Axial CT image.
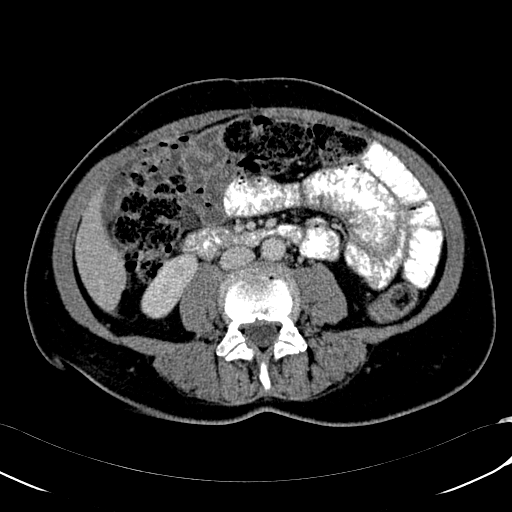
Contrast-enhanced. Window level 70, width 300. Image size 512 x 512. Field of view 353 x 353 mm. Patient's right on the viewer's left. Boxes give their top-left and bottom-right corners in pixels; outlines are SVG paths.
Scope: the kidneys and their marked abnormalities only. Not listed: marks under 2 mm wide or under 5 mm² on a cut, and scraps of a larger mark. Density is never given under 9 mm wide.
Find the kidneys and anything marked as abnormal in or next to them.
The right renal parenchyma is at x1=140 y1=253 x2=199 y2=320; the slice crosses its lower pole. The left kidney ends at about this level.
No focal abnormality is recorded in the right kidney on this cut.